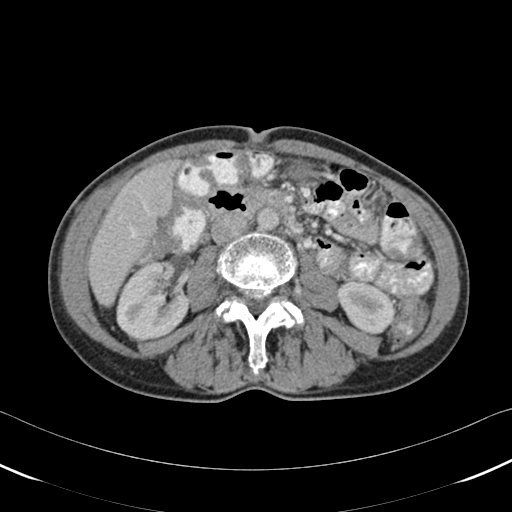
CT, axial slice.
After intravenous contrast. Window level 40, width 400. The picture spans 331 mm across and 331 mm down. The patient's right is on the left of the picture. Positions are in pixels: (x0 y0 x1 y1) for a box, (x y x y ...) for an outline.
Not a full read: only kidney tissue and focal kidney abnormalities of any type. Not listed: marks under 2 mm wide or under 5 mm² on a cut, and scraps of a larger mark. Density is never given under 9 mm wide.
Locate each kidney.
The right renal parenchyma is at (116 260 189 341), cut through its middle third. The left renal parenchyma is at (337 280 395 336); the slice crosses its lower third.
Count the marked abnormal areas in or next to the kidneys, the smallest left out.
None to list on this cut.
No lesion is recorded in the left kidney on this cut.